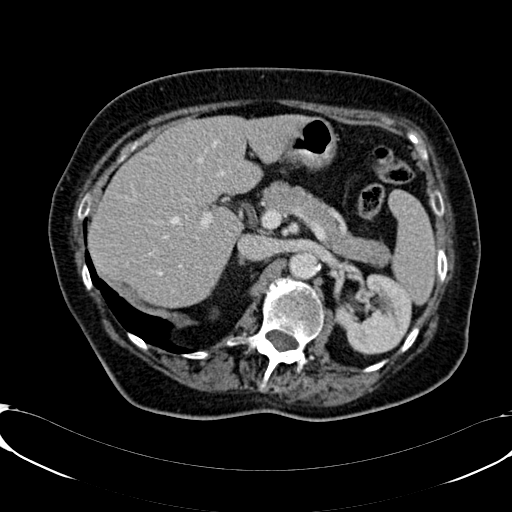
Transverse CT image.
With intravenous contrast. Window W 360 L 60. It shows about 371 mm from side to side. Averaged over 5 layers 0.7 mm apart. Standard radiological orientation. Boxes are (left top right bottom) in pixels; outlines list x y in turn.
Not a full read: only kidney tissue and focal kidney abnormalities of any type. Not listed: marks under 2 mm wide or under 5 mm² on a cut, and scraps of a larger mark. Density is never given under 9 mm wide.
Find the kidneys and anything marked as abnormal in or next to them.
This cut lies at the very end of the right kidney. Left kidney tissue: (337 272 414 356); the slice crosses its mid portion.
The left kidney shows no marked lesion here.